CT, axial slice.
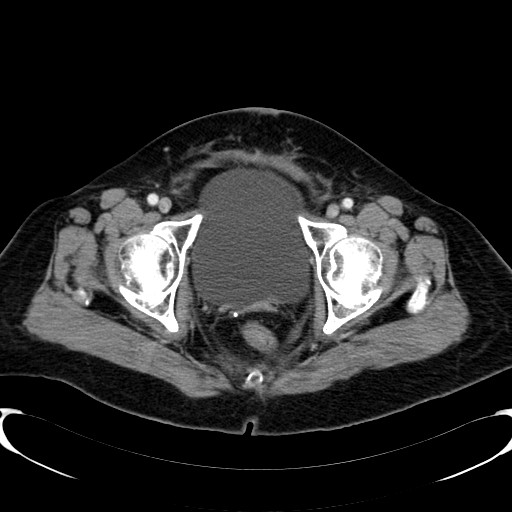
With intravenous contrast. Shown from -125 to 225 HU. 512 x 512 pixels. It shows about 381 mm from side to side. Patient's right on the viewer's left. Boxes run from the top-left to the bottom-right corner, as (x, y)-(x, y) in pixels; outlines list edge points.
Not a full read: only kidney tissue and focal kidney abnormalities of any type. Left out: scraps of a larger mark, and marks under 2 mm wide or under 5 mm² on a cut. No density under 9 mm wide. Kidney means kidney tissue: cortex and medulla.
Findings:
No kidney is on this slice, which lies roughly 16 cm below the level of the kidneys.